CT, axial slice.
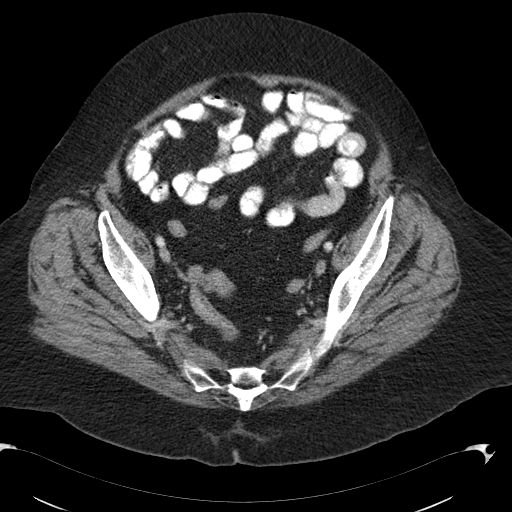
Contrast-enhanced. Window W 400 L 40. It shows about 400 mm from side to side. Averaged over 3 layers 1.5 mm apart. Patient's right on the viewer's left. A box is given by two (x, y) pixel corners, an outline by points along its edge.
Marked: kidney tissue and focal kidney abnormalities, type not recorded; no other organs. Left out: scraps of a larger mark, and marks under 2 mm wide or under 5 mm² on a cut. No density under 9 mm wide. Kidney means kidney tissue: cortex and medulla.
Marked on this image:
The slice lies below the level of the kidneys, by about 12 cm; no kidney tissue is cut.